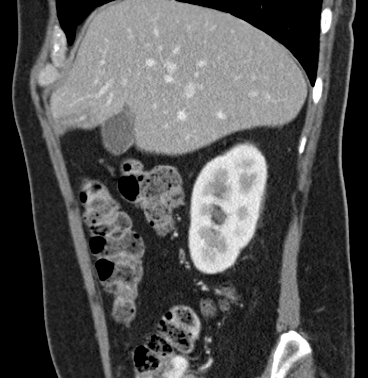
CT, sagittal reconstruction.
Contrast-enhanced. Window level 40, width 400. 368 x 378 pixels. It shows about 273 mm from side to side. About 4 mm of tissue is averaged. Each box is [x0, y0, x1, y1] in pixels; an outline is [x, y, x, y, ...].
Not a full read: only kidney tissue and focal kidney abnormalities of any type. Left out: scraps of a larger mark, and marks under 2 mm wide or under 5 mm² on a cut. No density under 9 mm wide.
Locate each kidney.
Right kidney tissue: outline [243, 144, 252, 145, 257, 148, 264, 157, 267, 165, 267, 179, 262, 196, 262, 205, 259, 211, 257, 225, 253, 236, 246, 246, 240, 250, 234, 264, 223, 271, 214, 274, 207, 274, 201, 272, 196, 267, 193, 262, 189, 246, 189, 230, 191, 222, 193, 190, 198, 177, 209, 162, 226, 153, 234, 147].
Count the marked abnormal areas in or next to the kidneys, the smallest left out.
None.
The right kidney shows no marked focal abnormality here.